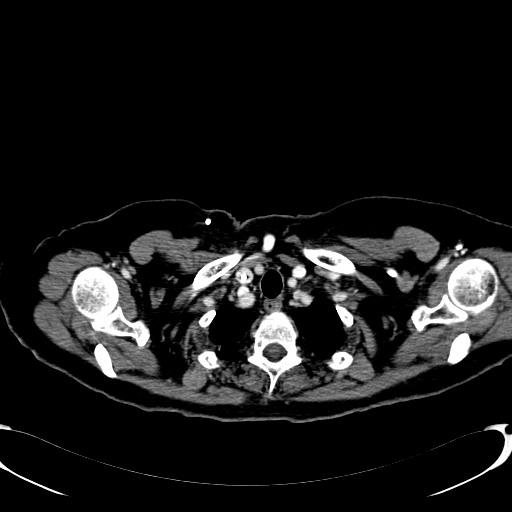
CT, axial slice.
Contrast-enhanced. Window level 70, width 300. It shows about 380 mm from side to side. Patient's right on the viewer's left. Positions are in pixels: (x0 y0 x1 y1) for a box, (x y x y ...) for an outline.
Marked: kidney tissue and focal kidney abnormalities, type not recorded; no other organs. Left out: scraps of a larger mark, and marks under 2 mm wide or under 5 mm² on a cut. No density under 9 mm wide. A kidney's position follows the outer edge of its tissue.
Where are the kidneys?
No kidney is on this slice, which lies roughly 24 cm above the level of the kidneys.
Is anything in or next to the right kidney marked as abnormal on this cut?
No.
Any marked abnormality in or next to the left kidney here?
No.